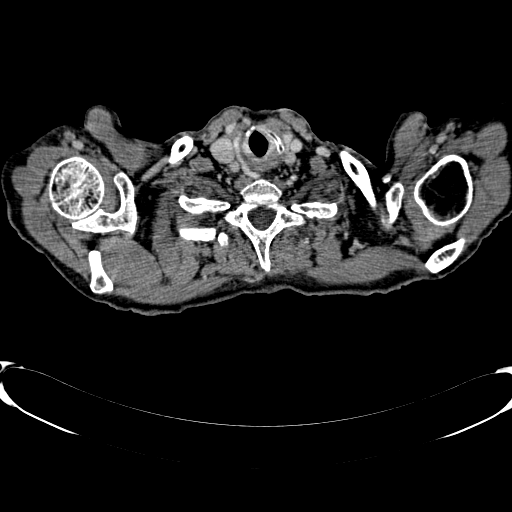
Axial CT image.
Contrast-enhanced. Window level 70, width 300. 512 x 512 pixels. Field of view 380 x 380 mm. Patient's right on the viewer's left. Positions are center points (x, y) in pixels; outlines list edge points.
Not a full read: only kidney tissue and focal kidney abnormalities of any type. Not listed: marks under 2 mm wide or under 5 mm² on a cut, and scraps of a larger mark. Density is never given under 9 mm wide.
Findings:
This slice is roughly 23 cm above the level of the kidneys and shows no kidney.